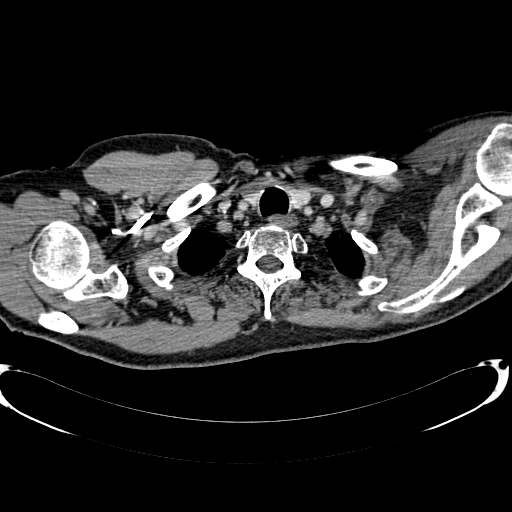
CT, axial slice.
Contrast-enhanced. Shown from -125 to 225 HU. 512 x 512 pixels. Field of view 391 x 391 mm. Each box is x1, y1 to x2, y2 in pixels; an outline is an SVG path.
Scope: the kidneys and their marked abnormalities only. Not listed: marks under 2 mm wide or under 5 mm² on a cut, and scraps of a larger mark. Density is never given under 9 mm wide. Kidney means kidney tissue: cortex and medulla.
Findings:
No kidney is on this slice, which lies roughly 28 cm above the level of the kidneys.